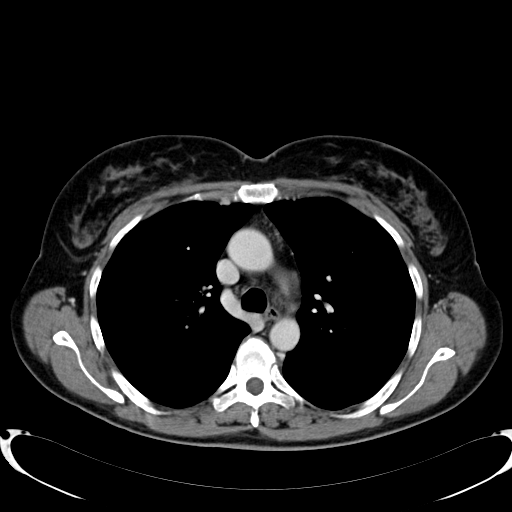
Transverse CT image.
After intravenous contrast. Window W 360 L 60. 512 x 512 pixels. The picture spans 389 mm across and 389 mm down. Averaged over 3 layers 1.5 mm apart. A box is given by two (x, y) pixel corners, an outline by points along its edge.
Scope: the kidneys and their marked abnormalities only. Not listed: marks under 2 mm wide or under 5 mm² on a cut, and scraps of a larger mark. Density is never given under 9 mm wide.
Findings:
The slice lies above the level of the kidneys, by about 16 cm; no kidney tissue is cut.